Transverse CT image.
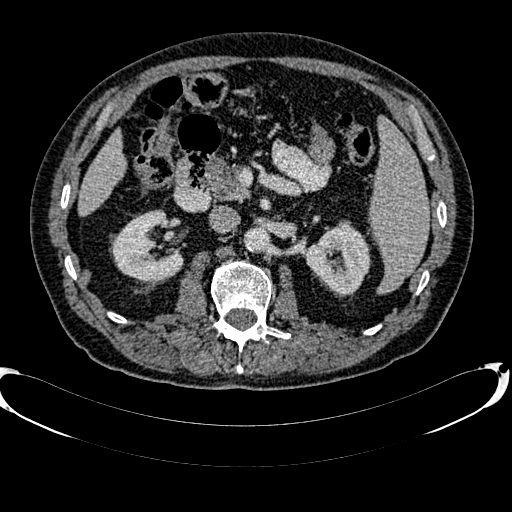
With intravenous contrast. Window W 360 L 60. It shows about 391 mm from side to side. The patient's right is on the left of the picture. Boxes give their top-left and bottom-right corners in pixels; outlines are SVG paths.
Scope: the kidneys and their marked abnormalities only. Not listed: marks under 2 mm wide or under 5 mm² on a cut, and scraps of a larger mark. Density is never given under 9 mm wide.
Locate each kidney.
Right kidney tissue: outline M151 211L164 212L165 221L164 223L157 225L151 232L148 233L147 239L151 242V247L148 251L149 254L152 255L156 261H159L161 258L165 257L166 255L173 254L175 251L182 257V266L175 274L169 276L166 279L159 280L155 283L143 282L142 280L132 278L131 276L124 274L118 267L117 263L115 262L113 255V244L115 238L122 231V229L137 216L143 215L144 213Z; the slice crosses its middle third. Left kidney tissue: outline M339 220L348 221L360 233V235L363 237L365 243L368 246L369 258L371 259V262L369 263L368 272L361 281L360 287L352 295L346 296L338 295L328 285L322 282L320 277L310 268L306 262V253L308 252L310 247L315 245L321 239L323 234L336 227Z, cut through its upper third.
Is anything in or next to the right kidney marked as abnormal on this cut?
No. No focal abnormality is marked in the right kidney on this image.
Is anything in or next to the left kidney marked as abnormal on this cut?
No. The left kidney shows no marked lesion here.